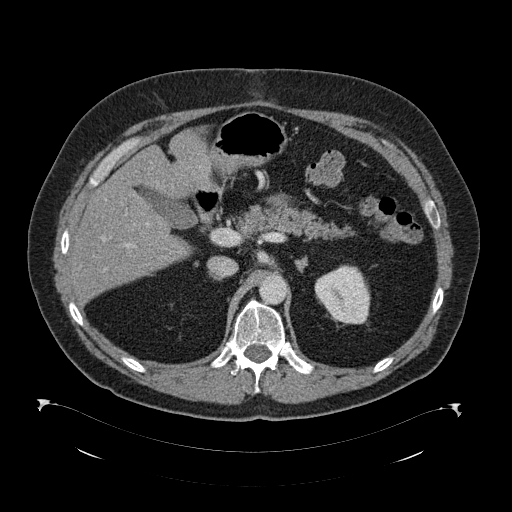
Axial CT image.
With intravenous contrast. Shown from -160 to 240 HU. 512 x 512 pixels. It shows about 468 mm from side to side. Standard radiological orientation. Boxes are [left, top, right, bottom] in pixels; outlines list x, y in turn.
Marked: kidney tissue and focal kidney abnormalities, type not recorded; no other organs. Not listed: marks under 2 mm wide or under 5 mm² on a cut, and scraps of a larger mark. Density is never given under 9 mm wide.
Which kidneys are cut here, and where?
No right kidney on this image. Left kidney [313, 264, 372, 326], cut through its upper third.
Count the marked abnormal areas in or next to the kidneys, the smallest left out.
None.
The left kidney shows no marked focal lesion here.